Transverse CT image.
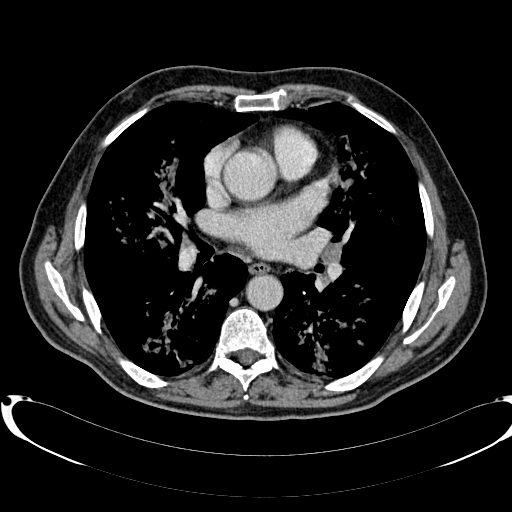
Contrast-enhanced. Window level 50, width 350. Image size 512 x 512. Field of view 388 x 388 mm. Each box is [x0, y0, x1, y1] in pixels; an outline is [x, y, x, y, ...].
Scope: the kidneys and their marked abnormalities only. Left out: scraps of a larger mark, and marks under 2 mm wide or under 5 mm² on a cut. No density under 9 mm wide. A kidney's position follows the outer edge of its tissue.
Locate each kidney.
No kidney is on this slice, which lies roughly 16 cm above the level of the kidneys.
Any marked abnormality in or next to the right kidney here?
No.
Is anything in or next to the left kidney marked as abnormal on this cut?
No.